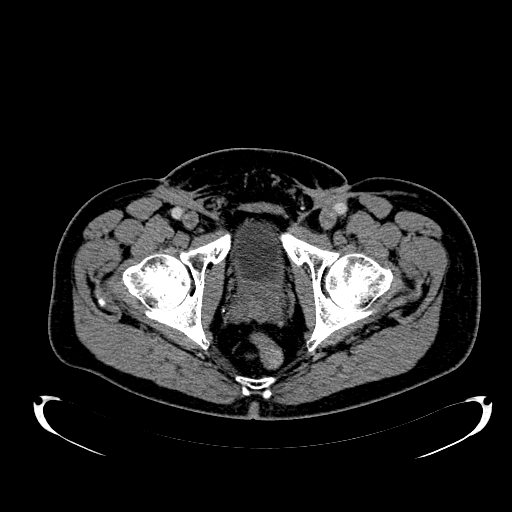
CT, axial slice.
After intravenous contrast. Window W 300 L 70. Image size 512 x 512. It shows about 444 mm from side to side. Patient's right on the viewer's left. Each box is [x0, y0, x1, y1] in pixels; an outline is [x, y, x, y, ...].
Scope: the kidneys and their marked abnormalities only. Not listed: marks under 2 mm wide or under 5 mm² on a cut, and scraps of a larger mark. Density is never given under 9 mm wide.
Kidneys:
This slice is roughly 18 cm below the level of the kidneys and shows no kidney.